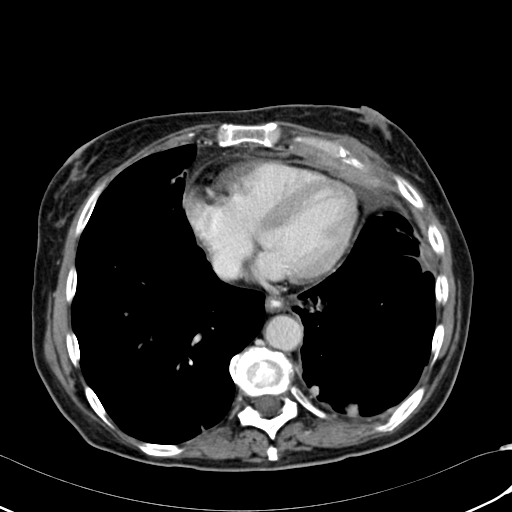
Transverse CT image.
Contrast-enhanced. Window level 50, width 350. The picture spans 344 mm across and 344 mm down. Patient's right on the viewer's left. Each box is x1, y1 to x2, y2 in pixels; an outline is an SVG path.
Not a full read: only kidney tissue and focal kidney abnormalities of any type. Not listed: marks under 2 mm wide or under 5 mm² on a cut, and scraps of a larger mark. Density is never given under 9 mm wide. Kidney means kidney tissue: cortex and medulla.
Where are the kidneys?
This slice is about 7 cm above the level of the kidneys and shows no kidney.
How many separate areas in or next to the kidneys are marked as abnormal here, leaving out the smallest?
None.